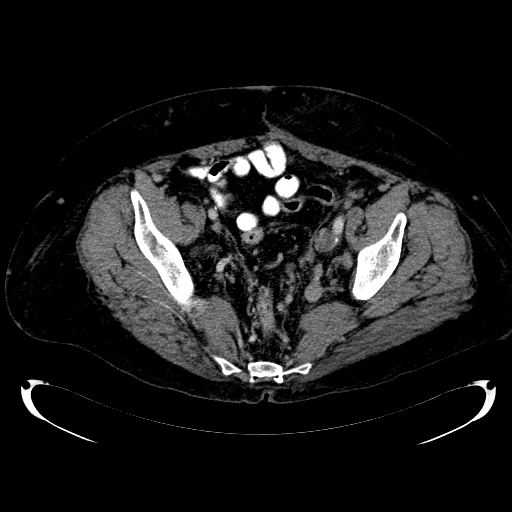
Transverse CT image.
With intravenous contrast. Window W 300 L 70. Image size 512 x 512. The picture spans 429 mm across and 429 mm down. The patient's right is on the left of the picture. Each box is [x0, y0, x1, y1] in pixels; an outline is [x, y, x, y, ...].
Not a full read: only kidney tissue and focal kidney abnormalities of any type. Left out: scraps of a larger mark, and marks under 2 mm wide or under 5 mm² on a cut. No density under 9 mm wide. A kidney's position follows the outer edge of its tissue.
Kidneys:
This slice is about 12 cm below the level of the kidney and shows no kidney.